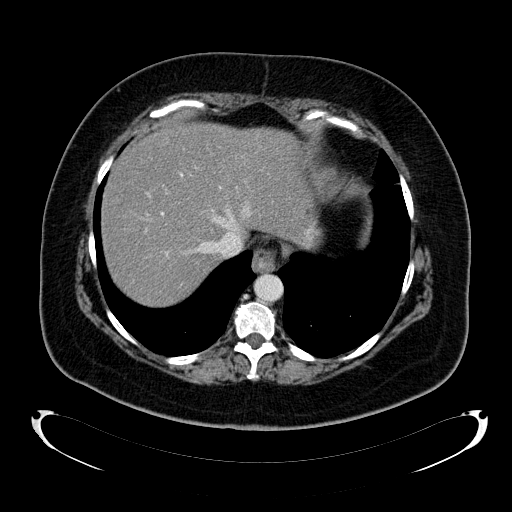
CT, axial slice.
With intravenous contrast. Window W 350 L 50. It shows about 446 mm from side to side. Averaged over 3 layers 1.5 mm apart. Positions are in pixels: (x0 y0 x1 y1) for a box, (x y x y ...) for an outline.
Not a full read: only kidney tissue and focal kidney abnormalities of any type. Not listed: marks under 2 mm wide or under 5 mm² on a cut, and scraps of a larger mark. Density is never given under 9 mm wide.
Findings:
No kidney is on this slice, which lies roughly 6 cm above the level of the kidneys.